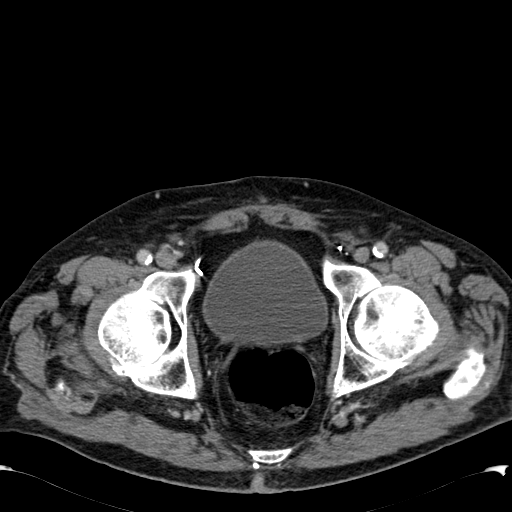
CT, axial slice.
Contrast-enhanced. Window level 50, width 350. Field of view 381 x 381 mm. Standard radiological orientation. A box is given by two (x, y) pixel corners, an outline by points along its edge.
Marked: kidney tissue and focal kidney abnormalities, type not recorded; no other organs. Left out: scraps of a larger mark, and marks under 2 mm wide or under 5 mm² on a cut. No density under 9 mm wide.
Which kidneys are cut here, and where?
The slice lies below the level of the kidneys, by roughly 18 cm; no kidney tissue is cut.
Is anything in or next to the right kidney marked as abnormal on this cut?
No.
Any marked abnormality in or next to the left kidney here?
No.